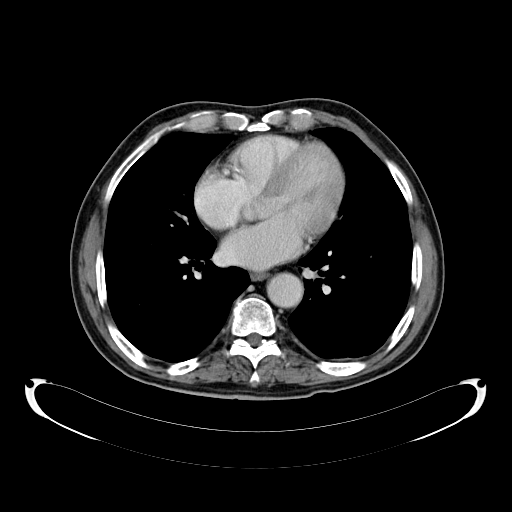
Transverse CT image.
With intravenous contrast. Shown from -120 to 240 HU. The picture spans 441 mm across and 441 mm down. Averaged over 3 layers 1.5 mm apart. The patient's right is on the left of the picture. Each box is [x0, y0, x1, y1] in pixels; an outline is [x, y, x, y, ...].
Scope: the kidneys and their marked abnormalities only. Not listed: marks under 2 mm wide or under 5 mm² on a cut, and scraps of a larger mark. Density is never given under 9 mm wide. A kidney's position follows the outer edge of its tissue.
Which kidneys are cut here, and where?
This slice is about 9 cm above the level of the kidneys and shows no kidney.
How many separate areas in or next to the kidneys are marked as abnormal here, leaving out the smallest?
None.